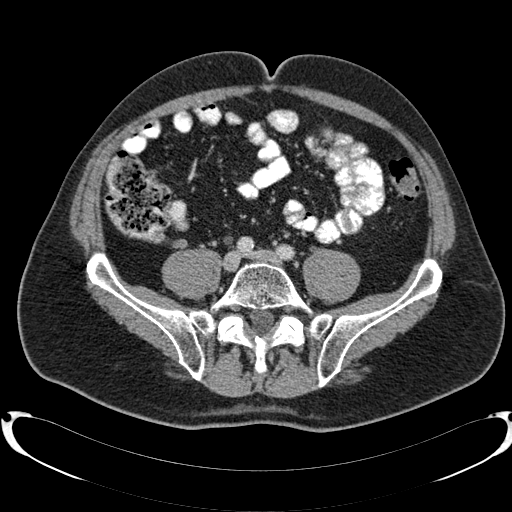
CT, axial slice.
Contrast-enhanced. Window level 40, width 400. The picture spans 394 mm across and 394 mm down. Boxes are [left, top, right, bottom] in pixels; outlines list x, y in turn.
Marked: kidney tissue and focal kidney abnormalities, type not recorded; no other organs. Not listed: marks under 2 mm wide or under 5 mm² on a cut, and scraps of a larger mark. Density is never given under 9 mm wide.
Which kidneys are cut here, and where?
The slice lies below the level of the kidneys, by about 5 cm; no kidney tissue is cut.
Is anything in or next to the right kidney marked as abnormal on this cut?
No.
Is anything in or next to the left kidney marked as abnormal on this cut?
No.